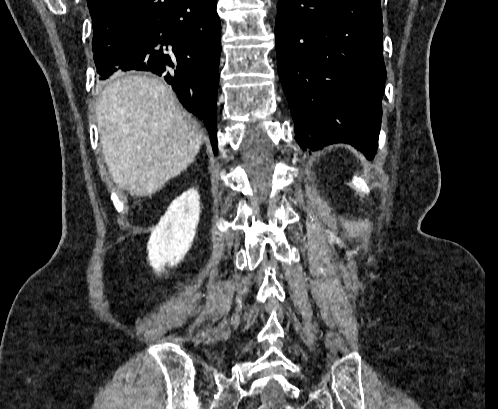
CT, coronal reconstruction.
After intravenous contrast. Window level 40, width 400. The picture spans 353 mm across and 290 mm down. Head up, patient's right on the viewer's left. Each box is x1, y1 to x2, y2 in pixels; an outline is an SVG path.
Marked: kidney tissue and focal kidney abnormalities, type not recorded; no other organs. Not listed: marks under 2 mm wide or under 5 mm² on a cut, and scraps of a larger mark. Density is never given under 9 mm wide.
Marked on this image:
Right kidney tissue: x1=146 y1=189 x2=202 y2=271. The left kidney is not seen on this cut.
No focal abnormality is marked in the right kidney on this image.